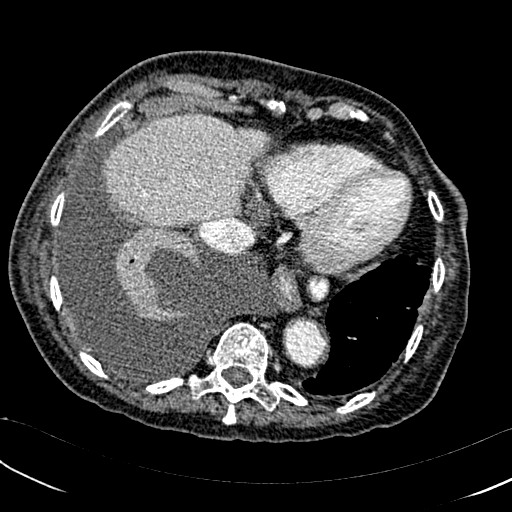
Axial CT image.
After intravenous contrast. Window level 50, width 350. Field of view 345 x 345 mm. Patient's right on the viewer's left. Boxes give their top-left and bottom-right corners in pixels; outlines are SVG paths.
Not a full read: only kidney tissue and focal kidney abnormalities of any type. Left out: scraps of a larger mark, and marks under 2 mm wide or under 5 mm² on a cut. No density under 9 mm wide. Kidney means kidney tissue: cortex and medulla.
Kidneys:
No kidney is on this slice, which lies about 4 cm above the level of the kidney.